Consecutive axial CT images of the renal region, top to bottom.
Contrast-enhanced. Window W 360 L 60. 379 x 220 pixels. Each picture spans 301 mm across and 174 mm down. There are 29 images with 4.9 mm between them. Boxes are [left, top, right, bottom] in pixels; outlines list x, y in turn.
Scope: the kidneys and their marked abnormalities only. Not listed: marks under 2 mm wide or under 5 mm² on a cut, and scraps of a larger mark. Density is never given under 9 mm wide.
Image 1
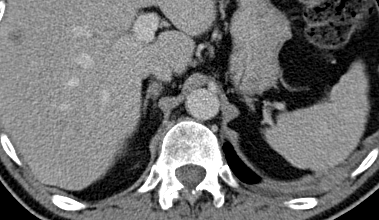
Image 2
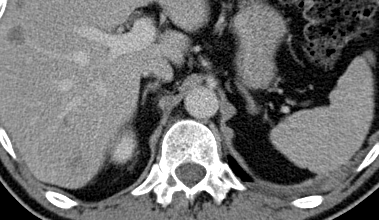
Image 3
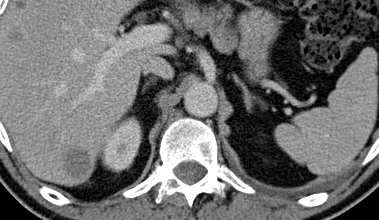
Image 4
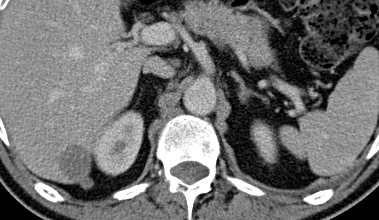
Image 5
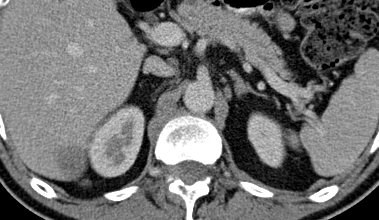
Right kidney: first seen on image 2. The left kidney comes into view on image 4. On image 4, right kidney [93, 110, 146, 177] and left kidney [250, 119, 279, 165]. No lesion is marked on images 1 to 5.
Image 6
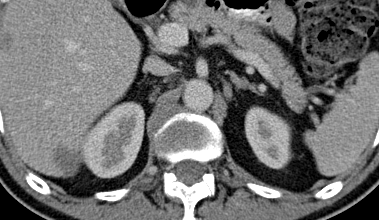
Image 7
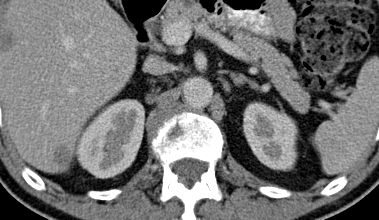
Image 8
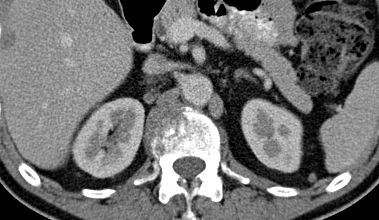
On image 6, right kidney [82, 101, 147, 180] and left kidney [243, 105, 292, 170]. Images 6 to 8: no lesion recorded.
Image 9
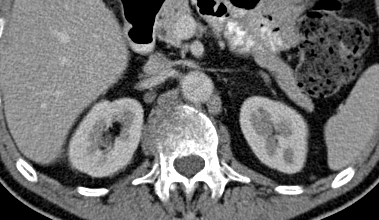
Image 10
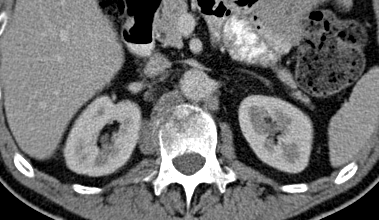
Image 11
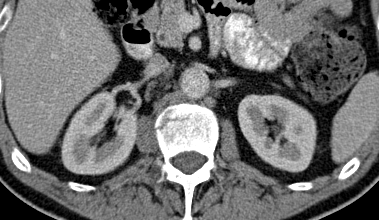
On image 10, right kidney [62, 94, 144, 179] and left kidney [237, 93, 314, 176]. Images 9 to 11: no lesion recorded.
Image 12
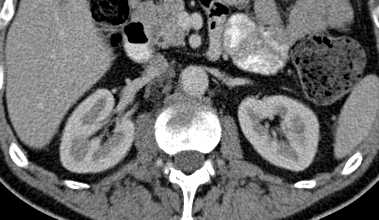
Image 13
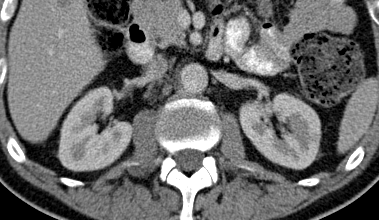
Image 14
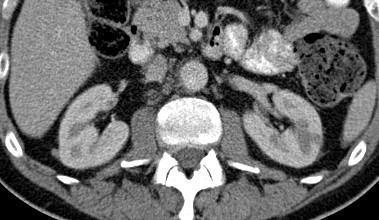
Image 12: right kidney [58, 87, 136, 175] and left kidney [236, 93, 321, 173]. Lesion of the right kidney, posterolateral interpolar region, 9 mm, seen on image 14, [51, 147, 63, 159].
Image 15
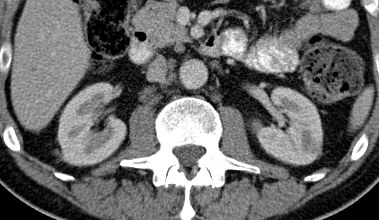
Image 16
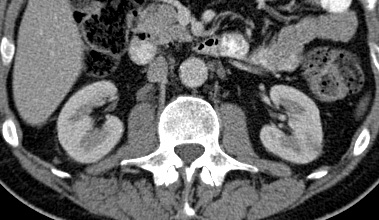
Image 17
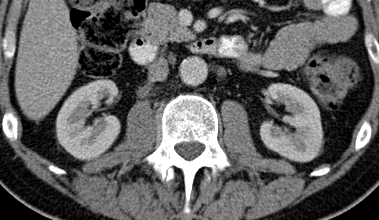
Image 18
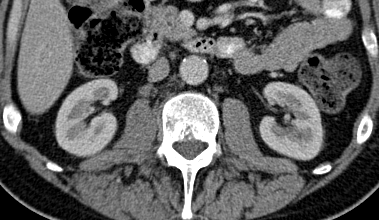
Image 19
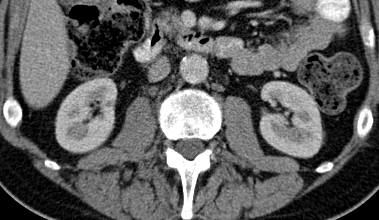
Image 17: right kidney [54, 77, 121, 163] and left kidney [258, 81, 325, 165].
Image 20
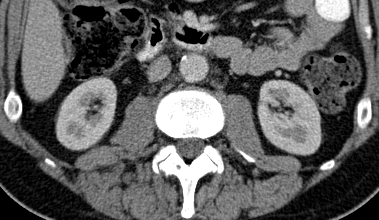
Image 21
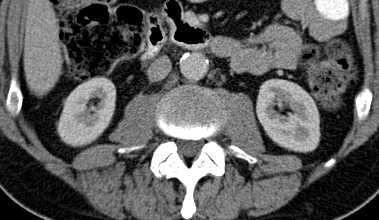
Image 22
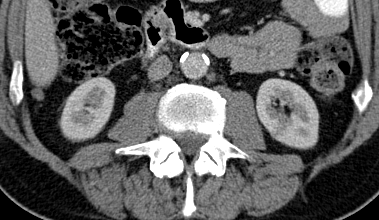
Image 22: right kidney [58, 76, 117, 143] and left kidney [254, 76, 321, 151]. A lesion on the left continues beyond image 22.
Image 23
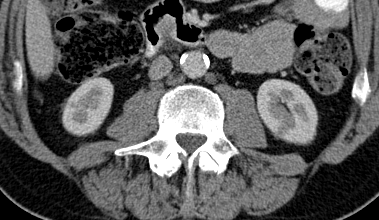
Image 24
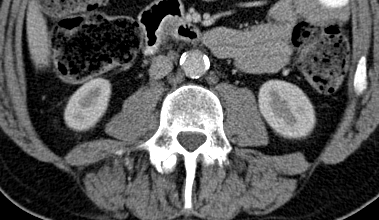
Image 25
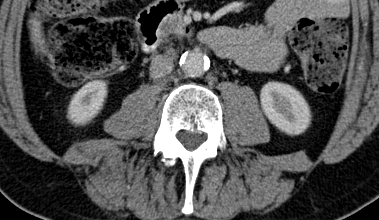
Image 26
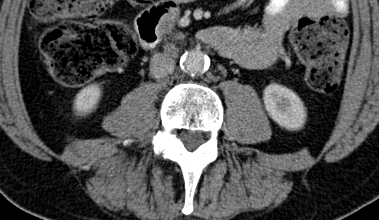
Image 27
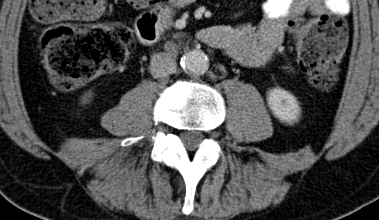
On image 27, left kidney [266, 86, 302, 125]. Lesion of the left kidney, posteromedial lower pole, 7 mm, seen from image 22 to 23; on image 23 it is at [274, 127, 283, 138]. Right kidney: last seen on image 26.
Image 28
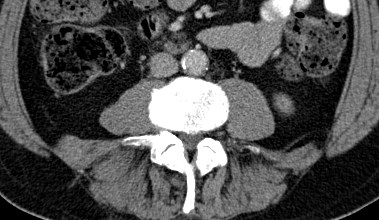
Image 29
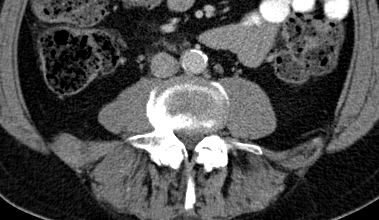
On image 28, left kidney [274, 93, 294, 114]. Images 28 to 29: no lesion recorded. The left kidney ends on image 28.
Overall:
The right kidney measures about 14 cm from pole to pole (tissue volume about 220 mL), with one marked lesion seen on these images.
The left kidney measures about 13 cm from pole to pole (tissue volume about 220 mL), with one marked lesion.